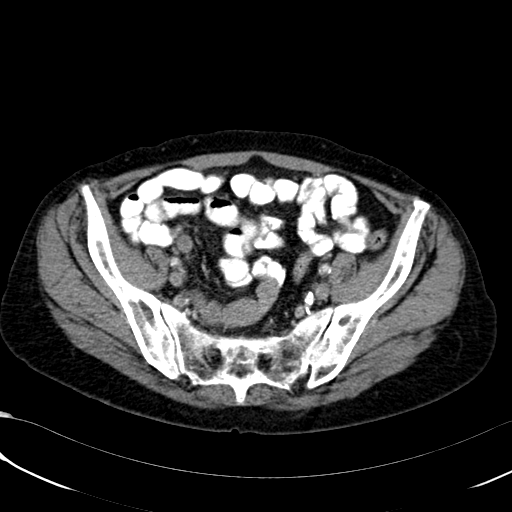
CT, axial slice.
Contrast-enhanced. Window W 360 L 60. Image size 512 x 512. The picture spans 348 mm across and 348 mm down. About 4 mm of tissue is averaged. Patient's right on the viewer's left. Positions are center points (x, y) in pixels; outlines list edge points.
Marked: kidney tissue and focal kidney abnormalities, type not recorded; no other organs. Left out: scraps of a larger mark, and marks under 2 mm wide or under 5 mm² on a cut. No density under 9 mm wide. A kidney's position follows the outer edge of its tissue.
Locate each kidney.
No kidney is on this slice, which lies about 9 cm below the level of the kidneys.
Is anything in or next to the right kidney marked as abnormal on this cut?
No.
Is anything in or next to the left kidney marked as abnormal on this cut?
No.